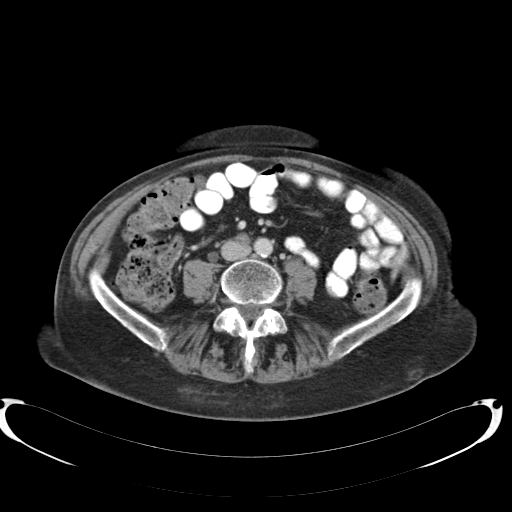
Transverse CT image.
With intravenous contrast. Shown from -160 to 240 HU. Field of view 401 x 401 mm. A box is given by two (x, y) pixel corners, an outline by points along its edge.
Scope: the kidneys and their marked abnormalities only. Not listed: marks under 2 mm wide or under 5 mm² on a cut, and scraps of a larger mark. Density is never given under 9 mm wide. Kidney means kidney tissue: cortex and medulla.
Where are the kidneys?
No kidney is on this slice, which lies less than 3 cm below the level of the kidneys.
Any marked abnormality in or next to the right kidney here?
No.
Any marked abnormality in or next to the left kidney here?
No.